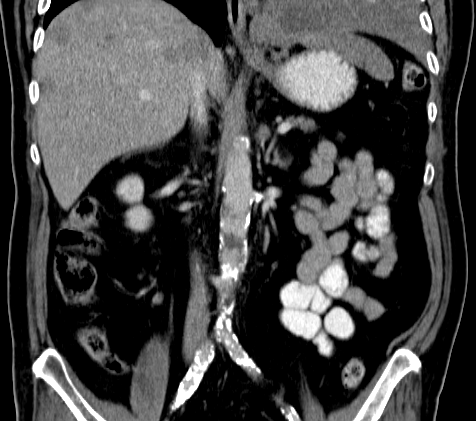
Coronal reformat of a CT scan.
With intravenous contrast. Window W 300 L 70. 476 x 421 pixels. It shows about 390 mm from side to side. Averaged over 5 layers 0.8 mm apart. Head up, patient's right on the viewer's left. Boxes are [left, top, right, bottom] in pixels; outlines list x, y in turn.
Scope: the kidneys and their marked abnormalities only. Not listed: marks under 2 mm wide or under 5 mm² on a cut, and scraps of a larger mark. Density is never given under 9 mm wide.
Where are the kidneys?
The right renal parenchyma is at [115, 175, 154, 234]. No left kidney on this image.
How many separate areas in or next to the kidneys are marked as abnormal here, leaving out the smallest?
None to list on this cut.